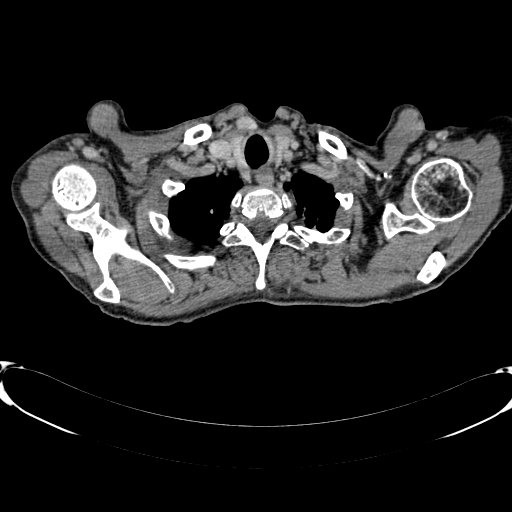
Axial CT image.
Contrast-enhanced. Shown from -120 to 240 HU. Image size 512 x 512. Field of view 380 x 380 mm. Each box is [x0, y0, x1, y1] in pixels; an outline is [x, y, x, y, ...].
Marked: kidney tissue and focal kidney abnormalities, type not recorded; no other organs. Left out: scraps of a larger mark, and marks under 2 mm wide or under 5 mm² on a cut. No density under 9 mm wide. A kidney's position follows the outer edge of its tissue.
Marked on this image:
This slice is about 22 cm above the level of the kidneys and shows no kidney.